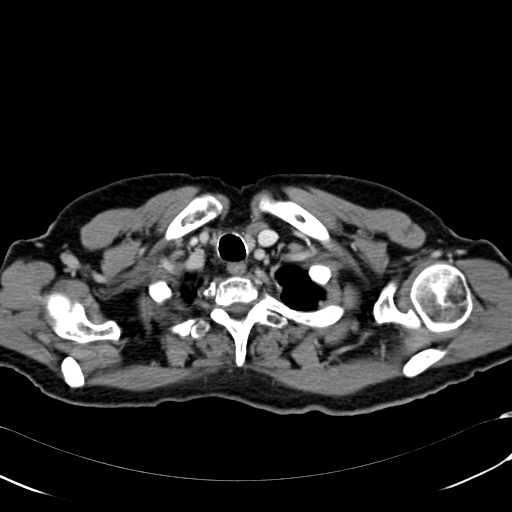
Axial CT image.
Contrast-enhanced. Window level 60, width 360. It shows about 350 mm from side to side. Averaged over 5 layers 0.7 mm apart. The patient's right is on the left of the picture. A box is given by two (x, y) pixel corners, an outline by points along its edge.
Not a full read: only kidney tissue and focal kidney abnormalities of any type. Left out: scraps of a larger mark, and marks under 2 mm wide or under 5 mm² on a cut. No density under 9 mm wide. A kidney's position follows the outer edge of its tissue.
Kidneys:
The slice lies above the level of the kidneys, by roughly 26 cm; no kidney tissue is cut.